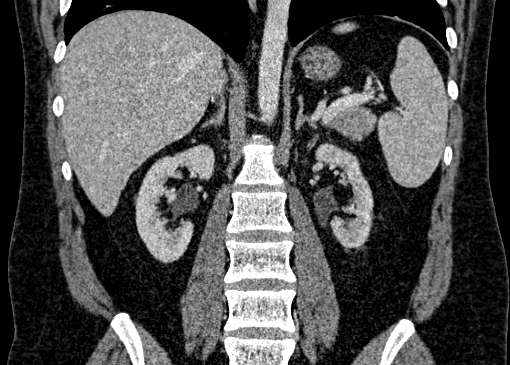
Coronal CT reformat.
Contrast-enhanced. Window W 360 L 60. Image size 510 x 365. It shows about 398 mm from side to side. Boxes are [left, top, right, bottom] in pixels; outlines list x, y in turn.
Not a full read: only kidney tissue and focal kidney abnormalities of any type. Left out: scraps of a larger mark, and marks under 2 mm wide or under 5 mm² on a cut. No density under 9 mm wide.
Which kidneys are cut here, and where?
Right kidney tissue: [134, 144, 216, 265]. Left kidney tissue: [315, 143, 375, 250].
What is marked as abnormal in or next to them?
No focal abnormality is marked in either kidney on this image.